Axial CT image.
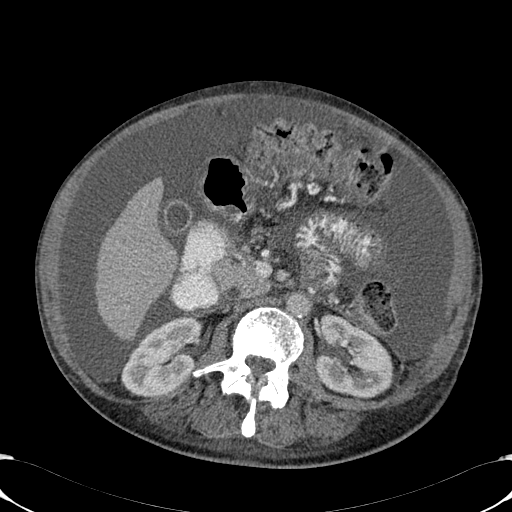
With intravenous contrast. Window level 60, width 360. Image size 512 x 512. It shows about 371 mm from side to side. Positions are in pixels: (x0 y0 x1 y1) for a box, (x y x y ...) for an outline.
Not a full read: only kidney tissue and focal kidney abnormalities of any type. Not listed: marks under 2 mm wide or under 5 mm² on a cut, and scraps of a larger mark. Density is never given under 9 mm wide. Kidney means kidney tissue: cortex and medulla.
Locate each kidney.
The right renal parenchyma is at (120 316 203 399), cut through its middle third. Left kidney (316 314 395 398), at the level of its middle third.
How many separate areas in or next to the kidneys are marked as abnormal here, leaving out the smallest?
None.
No focal lesion is recorded in either kidney on this cut.